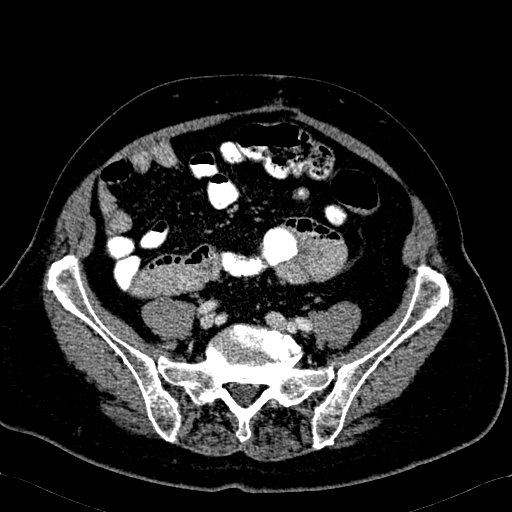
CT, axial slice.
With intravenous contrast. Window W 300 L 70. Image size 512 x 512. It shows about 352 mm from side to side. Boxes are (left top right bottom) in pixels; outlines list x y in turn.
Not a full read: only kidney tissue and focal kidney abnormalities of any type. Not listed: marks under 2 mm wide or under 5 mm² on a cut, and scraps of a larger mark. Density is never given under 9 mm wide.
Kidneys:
The slice lies below the level of the kidney, by about 6 cm; no kidney tissue is cut.